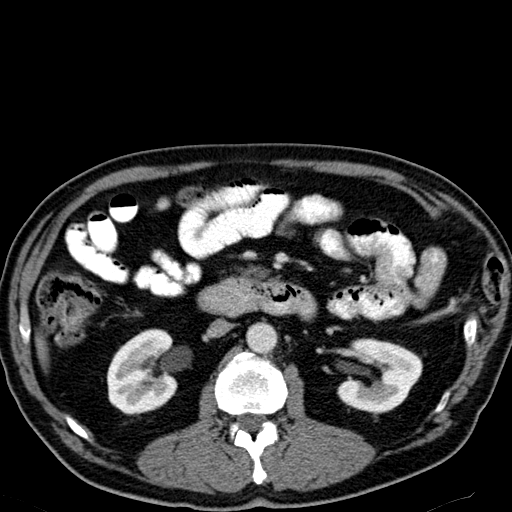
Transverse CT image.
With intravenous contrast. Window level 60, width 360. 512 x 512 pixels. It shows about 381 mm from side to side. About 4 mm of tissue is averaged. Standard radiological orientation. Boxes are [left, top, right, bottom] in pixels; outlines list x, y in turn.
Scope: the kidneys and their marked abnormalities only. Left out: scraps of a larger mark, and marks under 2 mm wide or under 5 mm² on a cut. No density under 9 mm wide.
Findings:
Right kidney tissue: [105, 328, 178, 416], cut through its mid portion. Left kidney [335, 338, 424, 415]; the slice crosses its mid portion.
No abnormality is recorded in the left kidney on this cut.